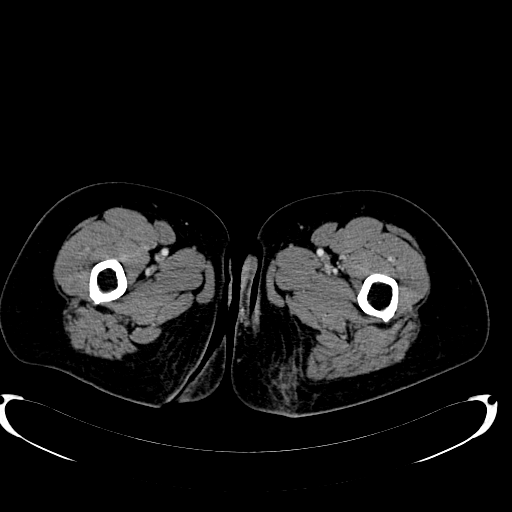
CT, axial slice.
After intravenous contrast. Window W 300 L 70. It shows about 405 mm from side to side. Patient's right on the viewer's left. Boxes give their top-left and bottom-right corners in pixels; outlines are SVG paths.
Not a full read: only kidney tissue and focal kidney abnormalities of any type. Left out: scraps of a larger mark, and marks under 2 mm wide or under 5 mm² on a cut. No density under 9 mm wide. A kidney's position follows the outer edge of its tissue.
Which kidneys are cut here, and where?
This slice is roughly 27 cm below the level of the kidney and shows no kidney.
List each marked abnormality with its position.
None.